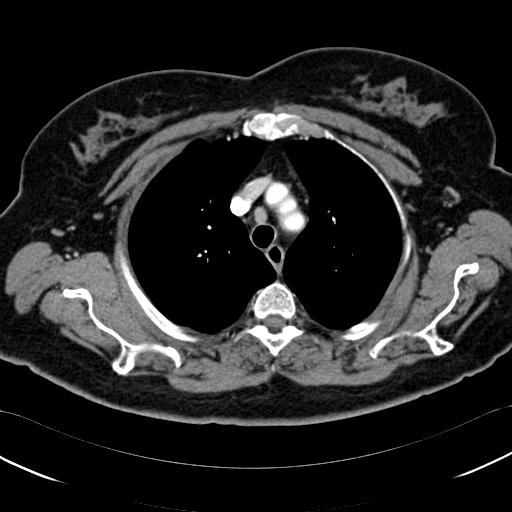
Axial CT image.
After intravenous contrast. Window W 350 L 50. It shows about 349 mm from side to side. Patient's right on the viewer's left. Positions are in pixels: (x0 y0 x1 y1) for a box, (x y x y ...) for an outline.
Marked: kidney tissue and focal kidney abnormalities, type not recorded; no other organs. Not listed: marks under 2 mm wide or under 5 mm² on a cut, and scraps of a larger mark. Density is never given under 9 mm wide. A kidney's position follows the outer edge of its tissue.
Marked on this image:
No kidney is on this slice, which lies about 17 cm above the level of the kidneys.